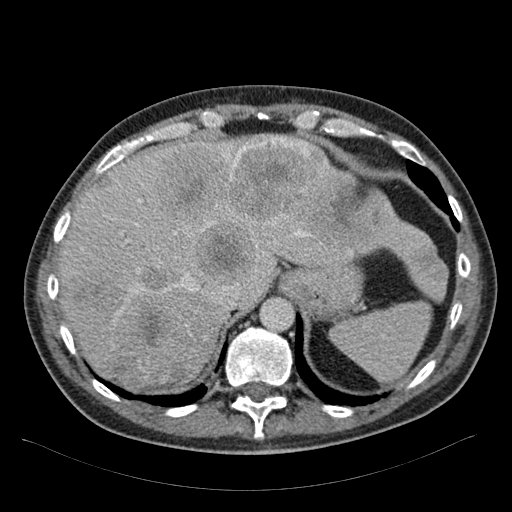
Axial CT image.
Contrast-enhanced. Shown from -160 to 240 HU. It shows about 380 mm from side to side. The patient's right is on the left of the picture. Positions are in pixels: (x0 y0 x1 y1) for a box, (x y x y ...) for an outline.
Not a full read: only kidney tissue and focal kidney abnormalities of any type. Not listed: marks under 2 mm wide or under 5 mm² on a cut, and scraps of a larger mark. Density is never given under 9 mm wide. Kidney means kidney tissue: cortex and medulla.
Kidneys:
The slice lies above the level of the kidneys, by less than 3 cm; no kidney tissue is cut.